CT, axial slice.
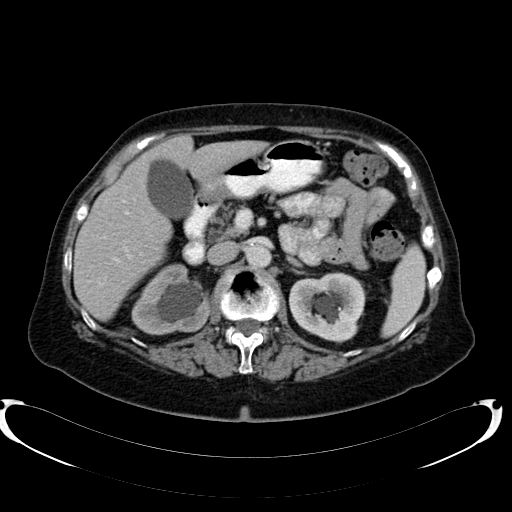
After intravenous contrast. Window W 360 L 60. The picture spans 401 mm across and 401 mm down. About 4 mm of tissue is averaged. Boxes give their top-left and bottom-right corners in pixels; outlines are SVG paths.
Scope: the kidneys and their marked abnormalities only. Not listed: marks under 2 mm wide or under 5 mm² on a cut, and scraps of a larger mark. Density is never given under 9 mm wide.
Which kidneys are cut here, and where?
Right kidney tissue: x1=130 y1=264 x2=211 y2=337, at the level of its middle third. Left kidney x1=287 y1=271 x2=367 y2=344.
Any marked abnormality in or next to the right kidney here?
No. The right kidney shows no marked focal abnormality here.
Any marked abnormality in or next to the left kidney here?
No. No focal abnormality is recorded in the left kidney on this cut.